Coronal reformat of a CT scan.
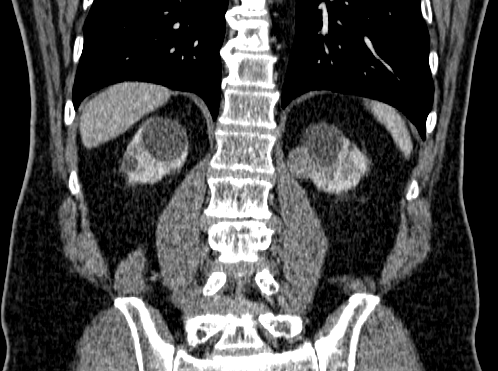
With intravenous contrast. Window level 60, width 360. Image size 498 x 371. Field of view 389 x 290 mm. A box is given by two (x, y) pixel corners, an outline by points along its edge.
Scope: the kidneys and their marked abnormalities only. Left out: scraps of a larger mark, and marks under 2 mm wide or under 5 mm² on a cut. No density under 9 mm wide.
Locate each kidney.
Right kidney tissue: outline (139, 129) (141, 138) (145, 144) (145, 150) (152, 157) (159, 161) (171, 163) (174, 159) (182, 155) (187, 150) (186, 159) (184, 161) (183, 166) (180, 169) (173, 169) (169, 172) (168, 175) (166, 175) (161, 180) (153, 182) (148, 186) (133, 186) (132, 182) (124, 173) (122, 173) (122, 170) (126, 173) (130, 173) (137, 169) (138, 161) (136, 157) (131, 156) (127, 152). Left kidney tissue: outline (344, 139) (348, 140) (361, 153) (364, 154) (367, 169) (363, 179) (354, 190) (351, 190) (349, 192) (343, 190) (341, 194) (336, 196) (330, 192) (320, 190) (312, 182) (310, 178) (314, 165) (321, 169) (323, 167) (329, 167) (338, 160) (344, 146).
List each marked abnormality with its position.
Lesion of the right kidney, lateral part, 1.5 x 1.5 cm, at (119, 153)-(140, 174); average density 10 HU, lower than the kidney tissue beside it (about 105 HU).
4.2 x 3.5 cm lesion of the right kidney, medial part, outline (152, 117) (173, 119) (174, 121) (178, 121) (184, 127) (187, 138) (185, 152) (173, 163) (164, 163) (162, 161) (157, 161) (150, 157) (150, 155) (144, 150) (145, 146) (141, 140) (139, 125) (143, 119) (150, 119); average density 10 HU, hypodense to the adjacent parenchyma (110 HU).
The right kidney has a lesion of 0.6 x 0.4 cm, medial part, at (168, 168)-(178, 174).
Lesion of the left kidney, medial part, 5.1 x 3.7 cm, outline (311, 123) (324, 123) (337, 129) (343, 135) (344, 148) (337, 163) (331, 167) (324, 167) (323, 169) (319, 169) (315, 166) (313, 168) (311, 173) (312, 176) (310, 178) (295, 179) (292, 177) (288, 167) (288, 154) (296, 148) (303, 148) (306, 151) (307, 150) (302, 135) (308, 125); mean about 20 HU, darker than the nearby kidney tissue (about 85 HU).
Lesion of the left kidney, at (339, 189)-(346, 197); only its edge is cut here.